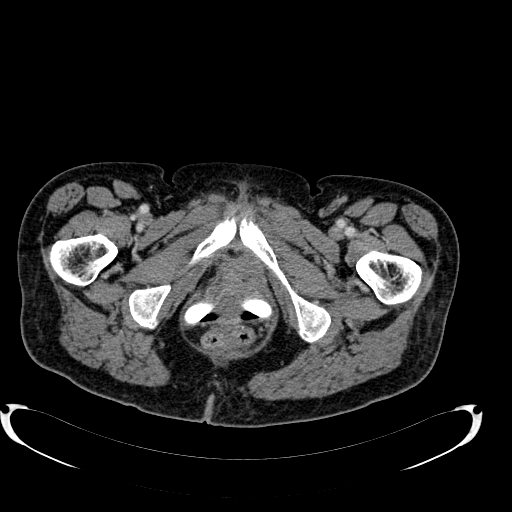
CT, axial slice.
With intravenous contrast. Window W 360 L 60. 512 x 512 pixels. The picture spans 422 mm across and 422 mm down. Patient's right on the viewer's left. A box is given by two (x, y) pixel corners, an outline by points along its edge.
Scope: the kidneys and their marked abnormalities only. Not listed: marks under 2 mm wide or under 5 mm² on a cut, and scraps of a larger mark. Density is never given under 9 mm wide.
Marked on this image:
This slice is roughly 22 cm below the level of the kidneys and shows no kidney.